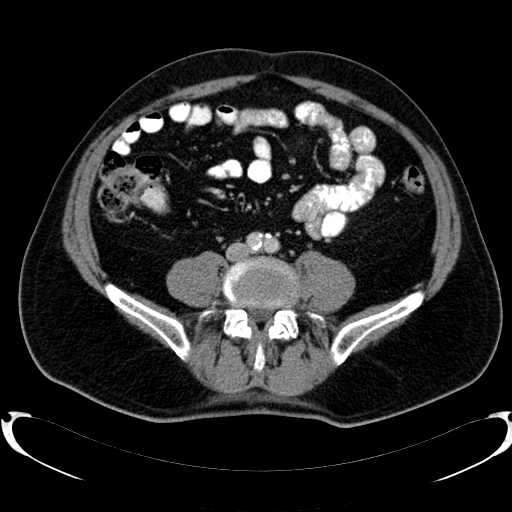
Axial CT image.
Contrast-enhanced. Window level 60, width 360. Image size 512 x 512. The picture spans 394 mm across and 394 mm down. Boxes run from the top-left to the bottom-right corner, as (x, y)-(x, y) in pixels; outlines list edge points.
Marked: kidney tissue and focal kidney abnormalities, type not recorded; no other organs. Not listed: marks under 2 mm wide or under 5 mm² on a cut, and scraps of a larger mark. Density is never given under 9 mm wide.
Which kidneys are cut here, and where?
This slice is about 3 cm below the level of the kidneys and shows no kidney.
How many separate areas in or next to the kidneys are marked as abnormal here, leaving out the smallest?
None.